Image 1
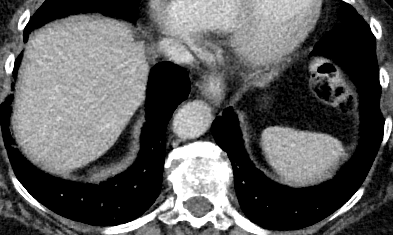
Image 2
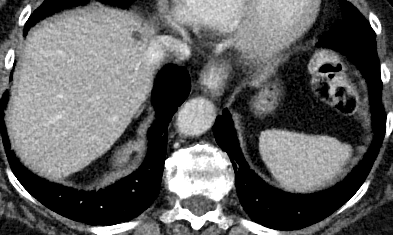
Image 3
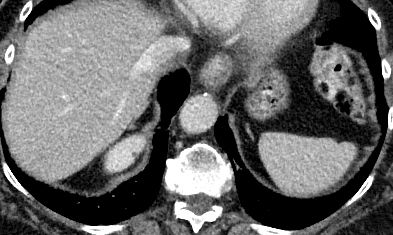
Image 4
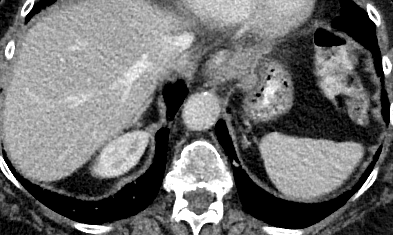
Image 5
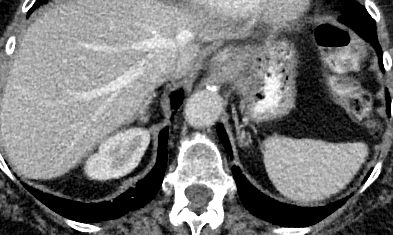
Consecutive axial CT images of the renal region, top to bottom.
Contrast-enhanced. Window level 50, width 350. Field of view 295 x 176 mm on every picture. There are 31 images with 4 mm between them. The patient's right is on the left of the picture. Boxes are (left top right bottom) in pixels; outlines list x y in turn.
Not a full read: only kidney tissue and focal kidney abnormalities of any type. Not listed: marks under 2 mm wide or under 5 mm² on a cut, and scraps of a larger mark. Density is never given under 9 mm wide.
The right kidney comes into view on image 2. On image 2, right kidney (115 141 139 166). No lesion is marked on images 1 to 5.
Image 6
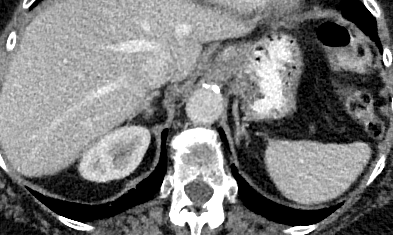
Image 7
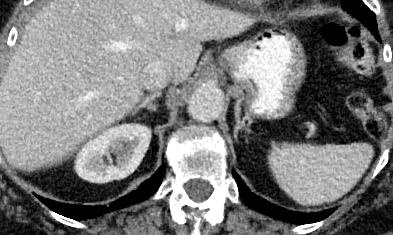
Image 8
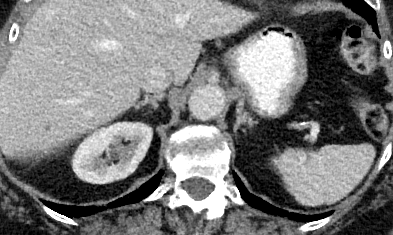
On image 8, right kidney (70 120 155 186). Images 6 to 8: no lesion recorded.
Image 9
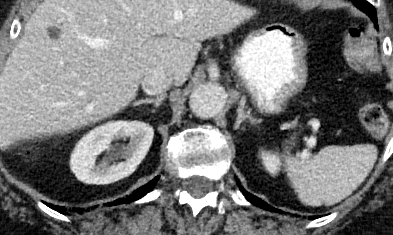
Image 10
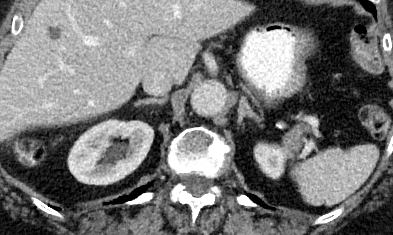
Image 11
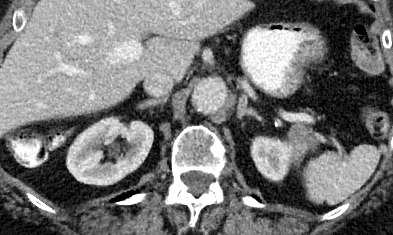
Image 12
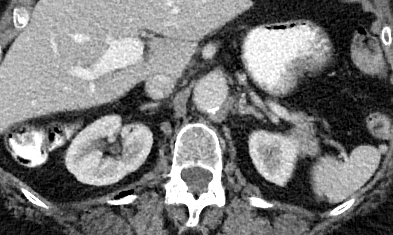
Left kidney: first seen on image 9. On image 9, right kidney (68 119 156 186) and left kidney (259 151 283 178). No lesion is marked on images 9 to 12.
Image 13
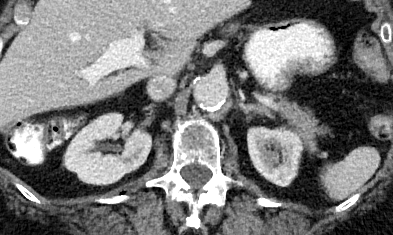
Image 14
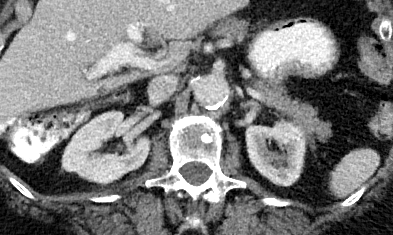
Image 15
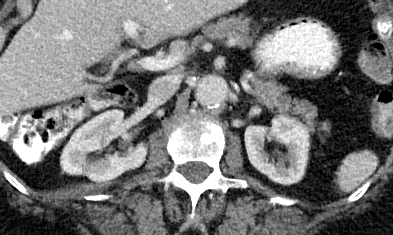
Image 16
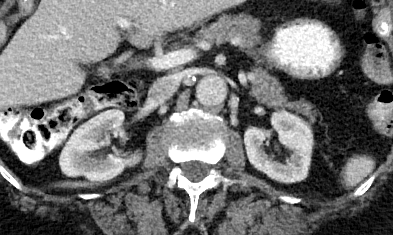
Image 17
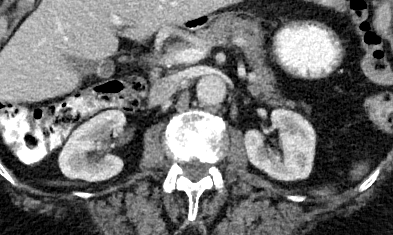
On image 14, right kidney (60 110 152 186) and left kidney (244 119 307 188). No lesion is marked on images 13 to 17.
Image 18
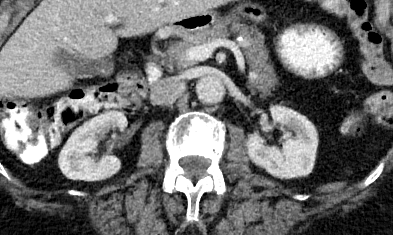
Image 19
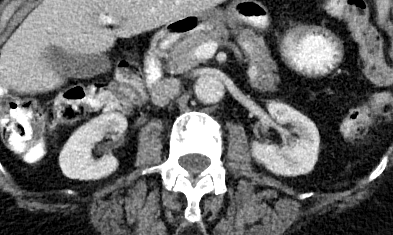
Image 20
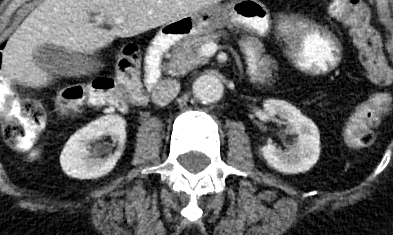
On image 19, right kidney (57 110 129 181) and left kidney (249 100 322 178). No lesion is marked on images 18 to 20.
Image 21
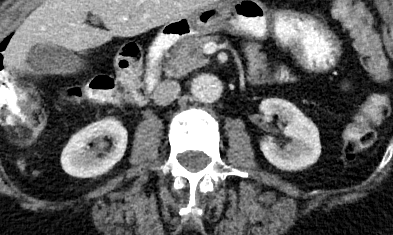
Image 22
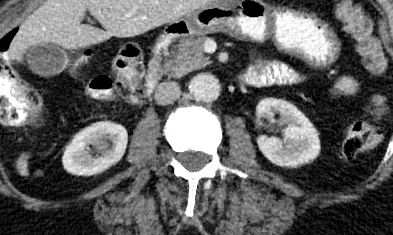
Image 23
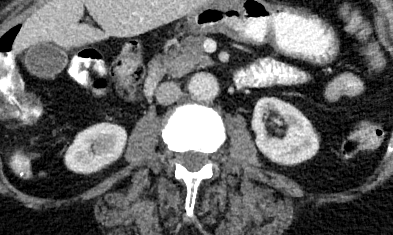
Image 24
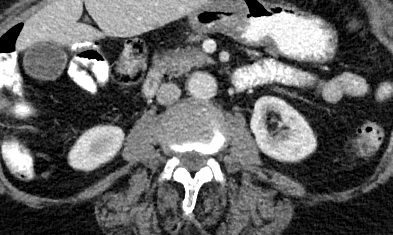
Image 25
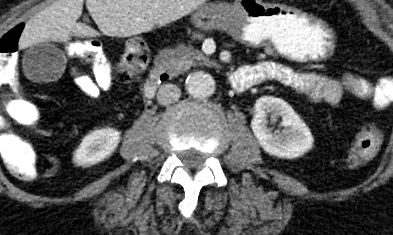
On image 21, right kidney (59 117 129 179) and left kidney (258 97 323 173). No lesion is marked on images 21 to 25.
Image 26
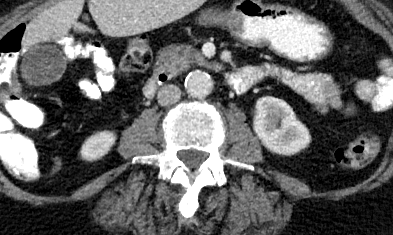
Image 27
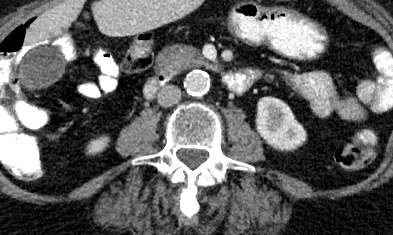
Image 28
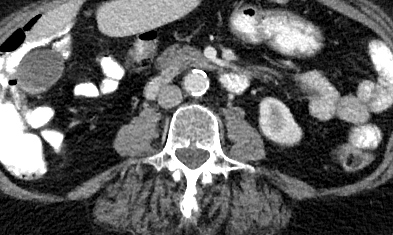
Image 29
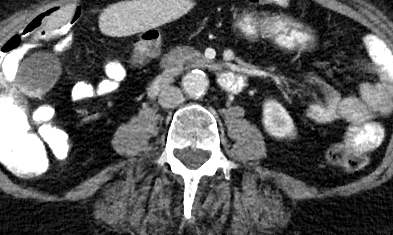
On image 29, left kidney (261 99 296 140). Images 26 to 29: no lesion recorded. Right kidney: last seen on image 27.
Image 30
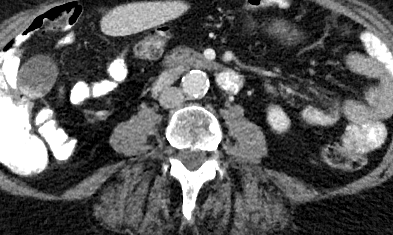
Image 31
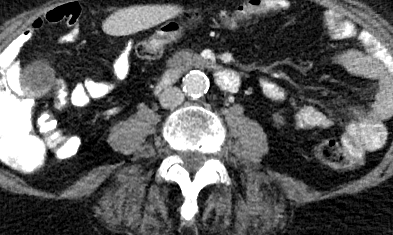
Images 30 to 31: no lesion recorded. The left kidney ends on image 30.
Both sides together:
The right kidney measures about 10.5 cm from pole to pole (tissue volume about 140 mL), with no marked lesions.
The left kidney measures about 10 cm from pole to pole (tissue volume about 110 mL), with no marked lesions.